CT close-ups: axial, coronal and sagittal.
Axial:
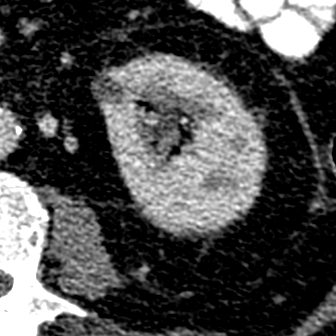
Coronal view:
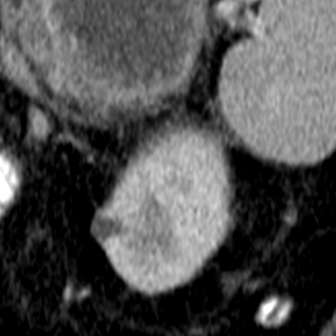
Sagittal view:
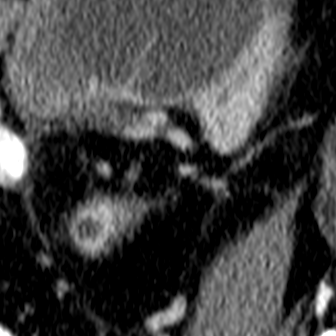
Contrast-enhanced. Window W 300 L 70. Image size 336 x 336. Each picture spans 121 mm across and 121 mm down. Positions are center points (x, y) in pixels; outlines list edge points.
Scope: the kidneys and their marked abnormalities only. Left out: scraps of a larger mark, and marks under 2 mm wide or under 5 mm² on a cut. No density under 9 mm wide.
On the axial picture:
Left kidney tissue: outline (150, 54) (169, 54) (175, 57) (180, 57) (182, 61) (194, 63) (196, 67) (204, 71) (210, 71) (214, 77) (218, 77) (221, 82) (226, 85) (241, 102) (244, 103) (244, 107) (252, 113) (256, 123) (260, 125) (262, 129) (263, 136) (266, 137) (269, 152) (269, 164) (266, 174) (262, 177) (260, 192) (256, 195) (254, 205) (250, 207) (237, 221) (228, 224) (218, 232) (168, 232) (162, 226) (149, 221) (149, 219) (143, 215) (143, 211) (135, 205) (133, 196) (130, 190) (126, 187) (126, 183) (122, 175) (122, 169) (119, 168) (116, 163) (114, 145) (110, 143) (108, 126) (106, 124) (106, 114) (102, 112) (102, 104) (107, 104) (109, 106) (123, 104) (126, 89) (105, 71) (116, 67) (122, 67) (125, 63) (136, 61) (139, 57).
15 by 11 mm focal lesion of the left kidney, anteromedial part, at center (108, 89); about 25 HU inside, darker than the nearby kidney tissue (about 115 HU).
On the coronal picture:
Left kidney tissue: outline (181, 134) (203, 135) (220, 147) (223, 152) (227, 162) (227, 176) (229, 183) (229, 224) (219, 247) (188, 282) (172, 291) (152, 297) (135, 291) (117, 273) (108, 257) (104, 242) (107, 238) (119, 233) (122, 230) (123, 226) (119, 220) (111, 217) (104, 217) (101, 214) (111, 198) (118, 182) (136, 159) (160, 142) (166, 141) (170, 138) (175, 138).
Mass next to the left kidney, outline (21, 0) (198, 0) (201, 33) (184, 77) (178, 87) (168, 95) (156, 101) (153, 107) (146, 112) (137, 113) (132, 117) (123, 118) (122, 119) (124, 121) (129, 122) (128, 125) (100, 125) (92, 121) (85, 114) (84, 107) (80, 102) (70, 94) (63, 92) (60, 87) (53, 83) (40, 68) (22, 32) (23, 21); cut off by the picture's edge; more likely adrenal than renal. 12 by 9 mm focal lesion of the left kidney, medial part, at center (107, 229).
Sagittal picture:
Left kidney tissue: in two parts, outline (94, 200) (124, 201) (135, 210) (135, 216) (103, 250) (89, 254) (80, 249) (73, 239) (72, 232) (77, 233) (82, 239) (92, 239) (97, 237) (104, 230) (104, 226) (100, 221) (94, 221) (89, 217) (77, 216) (79, 208) and outline (278, 21) (283, 22) (285, 25) (285, 43) (282, 49) (279, 69) (274, 78) (265, 107) (251, 134) (241, 147) (226, 153) (218, 152) (208, 142) (193, 102) (208, 92) (223, 76) (235, 69) (236, 64) (242, 55) (250, 47) (257, 44) (256, 37) (266, 22).
Mass next to the left kidney, outline (31, 0) (271, 0) (265, 19) (265, 24) (261, 32) (237, 64) (219, 80) (210, 91) (200, 93) (176, 105) (141, 106) (139, 111) (135, 113) (124, 117) (114, 117) (107, 121) (97, 122) (93, 125) (63, 125) (57, 121) (31, 120) (17, 112) (19, 106) (9, 87) (6, 62) (14, 35); cut off by the picture's edge; more likely adrenal than renal. The left kidney has a focal lesion of 11 by 8 mm, at center (89, 228).
Axial center (108, 89), coronal center (107, 229) and sagittal center (89, 228) show the same focal lesion: left kidney, 13 mm wide, 12 mm deep and 9 mm tall on these cuts.